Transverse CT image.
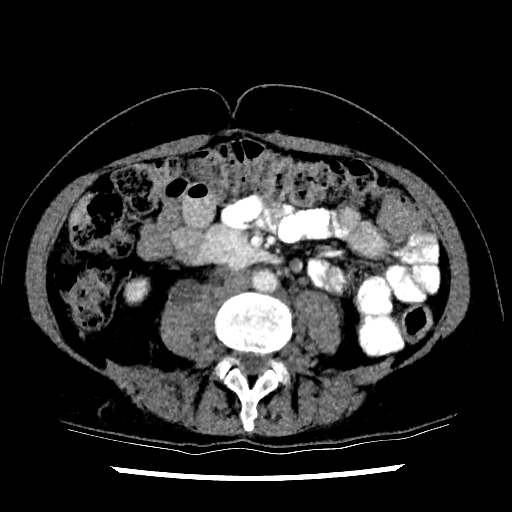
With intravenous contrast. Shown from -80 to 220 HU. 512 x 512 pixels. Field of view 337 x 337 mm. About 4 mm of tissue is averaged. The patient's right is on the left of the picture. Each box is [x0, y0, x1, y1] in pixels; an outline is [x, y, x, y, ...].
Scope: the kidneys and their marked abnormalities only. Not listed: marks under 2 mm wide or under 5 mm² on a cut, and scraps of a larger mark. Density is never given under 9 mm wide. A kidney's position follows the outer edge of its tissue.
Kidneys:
Right kidney tissue: [124, 276, 152, 306], cut through its lower pole. This cut lies at the very end of the left kidney.
No focal abnormality is recorded in the right kidney on this cut.